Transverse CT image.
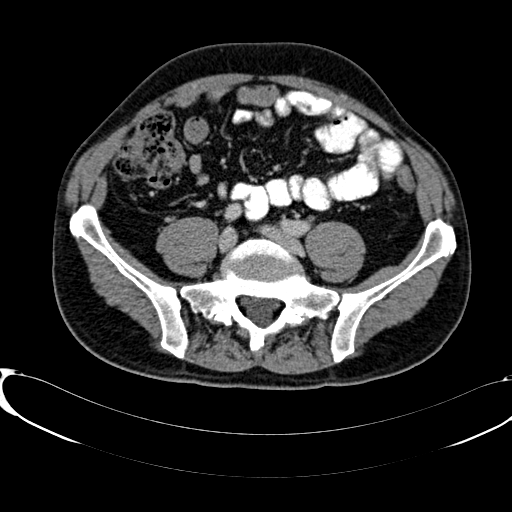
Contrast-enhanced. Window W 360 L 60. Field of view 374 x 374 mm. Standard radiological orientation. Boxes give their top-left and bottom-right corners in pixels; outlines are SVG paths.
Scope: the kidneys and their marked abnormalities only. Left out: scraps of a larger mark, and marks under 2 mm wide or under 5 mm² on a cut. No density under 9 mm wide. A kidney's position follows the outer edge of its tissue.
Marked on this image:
The slice lies below the level of the kidneys, by about 6 cm; no kidney tissue is cut.